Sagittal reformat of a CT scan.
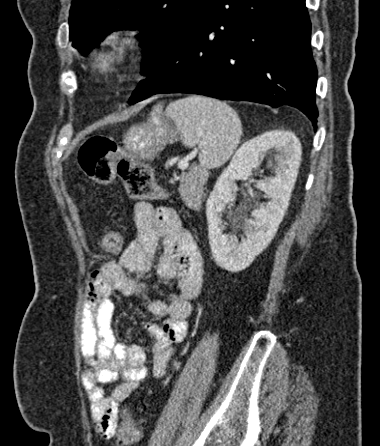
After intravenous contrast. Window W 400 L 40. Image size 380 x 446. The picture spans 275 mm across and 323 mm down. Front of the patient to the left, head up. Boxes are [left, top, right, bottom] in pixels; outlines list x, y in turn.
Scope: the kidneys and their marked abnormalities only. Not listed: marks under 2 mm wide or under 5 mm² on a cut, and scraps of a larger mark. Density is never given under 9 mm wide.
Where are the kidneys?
Left kidney [204, 127, 305, 274].
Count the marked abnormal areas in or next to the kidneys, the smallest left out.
None.
No focal abnormality is marked in the left kidney on this image.